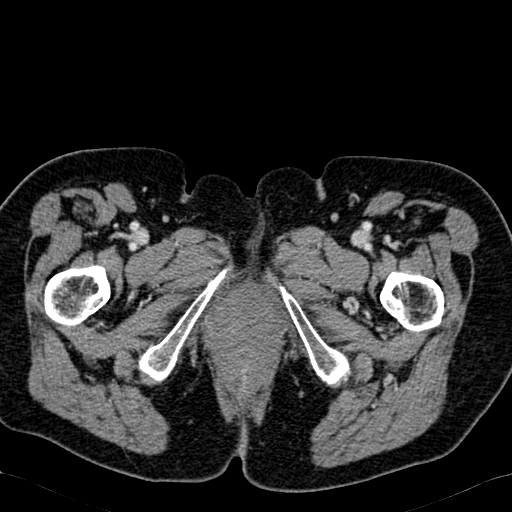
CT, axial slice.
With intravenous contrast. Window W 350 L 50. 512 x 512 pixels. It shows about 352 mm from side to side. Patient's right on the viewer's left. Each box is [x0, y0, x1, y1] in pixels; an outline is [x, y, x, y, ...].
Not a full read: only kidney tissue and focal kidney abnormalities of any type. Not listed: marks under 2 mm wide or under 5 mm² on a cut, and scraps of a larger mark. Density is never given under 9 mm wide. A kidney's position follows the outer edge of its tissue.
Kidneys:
This slice is about 21 cm below the level of the kidney and shows no kidney.